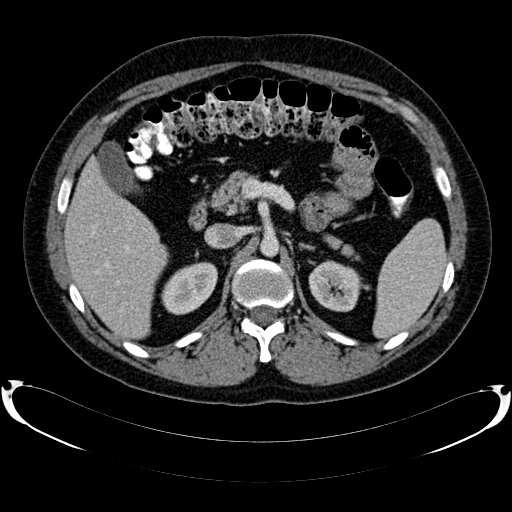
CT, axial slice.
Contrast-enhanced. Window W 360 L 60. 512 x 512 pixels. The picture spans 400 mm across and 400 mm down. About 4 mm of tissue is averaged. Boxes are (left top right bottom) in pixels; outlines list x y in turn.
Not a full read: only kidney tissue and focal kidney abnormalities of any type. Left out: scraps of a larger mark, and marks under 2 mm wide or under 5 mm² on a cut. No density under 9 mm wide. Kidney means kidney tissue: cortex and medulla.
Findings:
Right kidney tissue: outline (202 262 209 262 210 264 214 265 216 270 218 271 218 280 216 281 214 291 212 292 209 298 195 310 184 314 173 314 172 312 168 311 168 309 164 306 163 303 163 291 165 284 180 269 186 268 187 266 191 265 201 264), cut through its upper third. Left kidney tissue: outline (326 261 337 262 338 264 347 266 348 268 355 270 358 277 360 278 360 293 358 294 356 305 351 311 343 312 330 310 329 308 321 305 312 296 310 284 308 283 310 274 315 269 316 266), at the level of its upper third.
No lesion is recorded in either kidney on this cut.